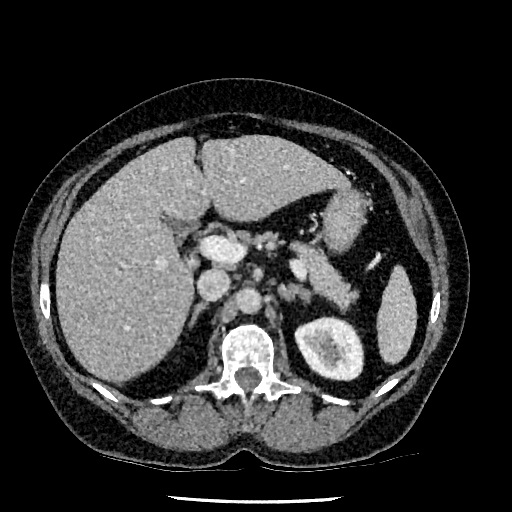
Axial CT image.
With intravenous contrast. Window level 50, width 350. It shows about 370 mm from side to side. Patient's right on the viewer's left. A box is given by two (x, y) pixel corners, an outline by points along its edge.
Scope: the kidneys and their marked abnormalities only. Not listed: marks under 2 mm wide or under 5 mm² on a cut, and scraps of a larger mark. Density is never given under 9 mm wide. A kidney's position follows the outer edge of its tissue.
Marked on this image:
No right kidney on this image. Left kidney tissue: (293, 316)-(365, 382), cut through its upper third.
The left kidney shows no marked focal lesion here.